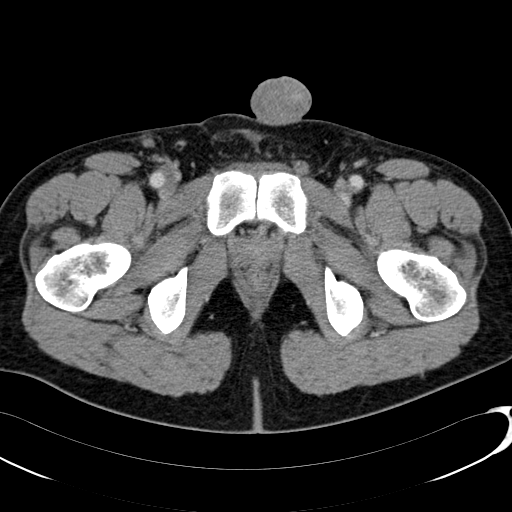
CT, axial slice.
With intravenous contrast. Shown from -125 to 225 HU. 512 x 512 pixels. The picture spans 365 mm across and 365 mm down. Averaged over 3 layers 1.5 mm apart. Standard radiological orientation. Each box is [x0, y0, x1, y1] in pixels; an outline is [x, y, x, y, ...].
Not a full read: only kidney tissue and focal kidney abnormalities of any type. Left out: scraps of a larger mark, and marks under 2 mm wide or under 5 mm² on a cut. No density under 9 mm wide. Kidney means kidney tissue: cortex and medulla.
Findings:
The slice lies below the level of the kidneys, by about 22 cm; no kidney tissue is cut.